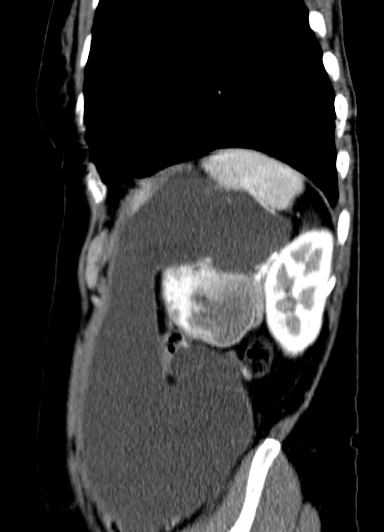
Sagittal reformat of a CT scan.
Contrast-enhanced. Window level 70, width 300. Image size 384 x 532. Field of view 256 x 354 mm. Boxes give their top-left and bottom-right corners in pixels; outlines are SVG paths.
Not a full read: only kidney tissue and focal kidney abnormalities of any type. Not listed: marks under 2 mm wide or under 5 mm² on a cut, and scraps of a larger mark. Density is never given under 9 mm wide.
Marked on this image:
Left kidney tissue: x1=264 y1=227 x2=335 y2=356.
No focal abnormality is marked in the left kidney on this image.